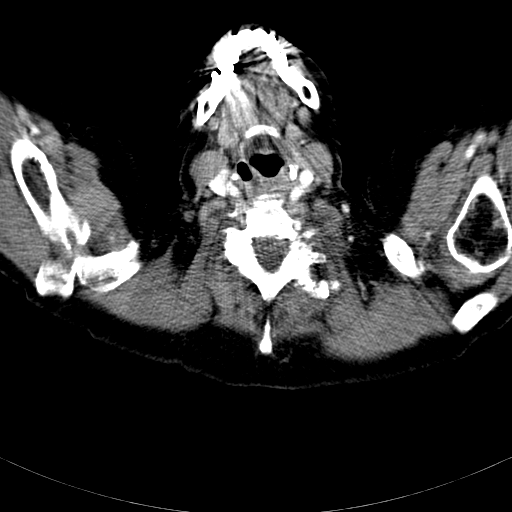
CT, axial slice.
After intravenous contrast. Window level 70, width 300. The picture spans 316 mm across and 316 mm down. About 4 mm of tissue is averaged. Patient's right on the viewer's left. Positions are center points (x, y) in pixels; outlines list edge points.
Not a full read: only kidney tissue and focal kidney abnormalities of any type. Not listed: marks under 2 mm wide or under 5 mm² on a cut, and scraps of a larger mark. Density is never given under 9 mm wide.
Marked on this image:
The slice lies above the level of the kidneys, by roughly 21 cm; no kidney tissue is cut.